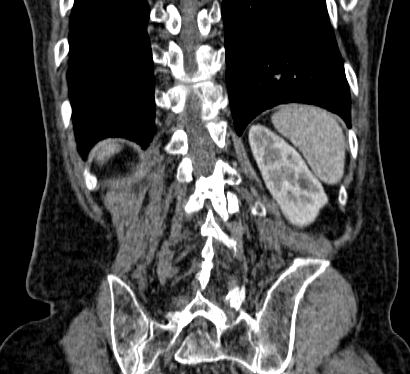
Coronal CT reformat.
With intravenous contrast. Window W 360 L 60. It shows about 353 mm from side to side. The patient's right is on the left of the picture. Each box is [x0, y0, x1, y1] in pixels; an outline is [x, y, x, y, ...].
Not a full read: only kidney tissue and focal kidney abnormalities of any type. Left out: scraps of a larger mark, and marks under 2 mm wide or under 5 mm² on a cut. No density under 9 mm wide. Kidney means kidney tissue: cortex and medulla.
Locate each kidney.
On the right, this cut meets only the focal abnormality; it joins the kidney tissue on other slices. Left kidney tissue: [247, 122, 330, 232].
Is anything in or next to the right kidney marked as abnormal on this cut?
Yes. Focal abnormality of the right kidney, at [125, 163, 137, 170]; seen only at its margin on this cut.
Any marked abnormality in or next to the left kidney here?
Yes. The left kidney has a focal abnormality of 11 by 10 mm, lateral interpolar region, at [296, 177, 310, 191]; attenuation near 10 HU, near water density.